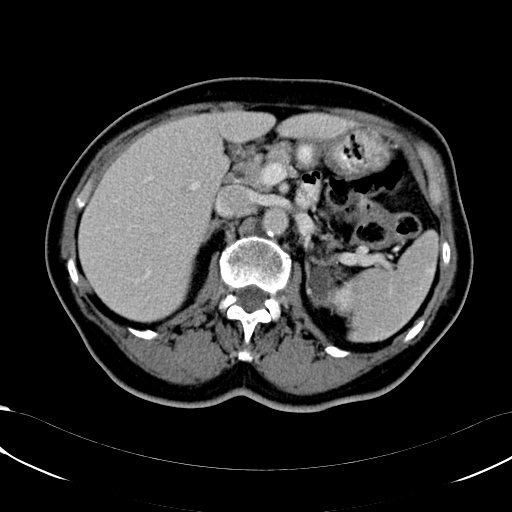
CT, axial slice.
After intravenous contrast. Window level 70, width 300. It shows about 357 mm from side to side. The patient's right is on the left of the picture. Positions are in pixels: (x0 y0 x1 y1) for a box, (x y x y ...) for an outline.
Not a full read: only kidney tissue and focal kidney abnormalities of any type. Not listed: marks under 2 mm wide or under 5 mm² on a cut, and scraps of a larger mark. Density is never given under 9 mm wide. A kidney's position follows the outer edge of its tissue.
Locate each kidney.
The right kidney ends at about this level. Left kidney tissue: (331 284 353 314), at the level of its upper third.
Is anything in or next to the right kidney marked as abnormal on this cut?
No.
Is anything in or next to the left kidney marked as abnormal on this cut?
No. No focal abnormality is marked in the left kidney on this image.